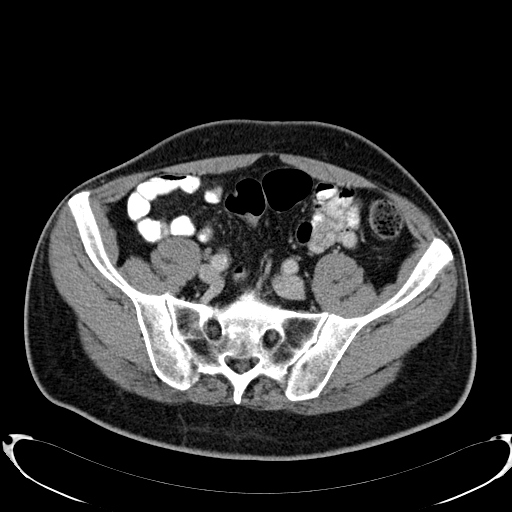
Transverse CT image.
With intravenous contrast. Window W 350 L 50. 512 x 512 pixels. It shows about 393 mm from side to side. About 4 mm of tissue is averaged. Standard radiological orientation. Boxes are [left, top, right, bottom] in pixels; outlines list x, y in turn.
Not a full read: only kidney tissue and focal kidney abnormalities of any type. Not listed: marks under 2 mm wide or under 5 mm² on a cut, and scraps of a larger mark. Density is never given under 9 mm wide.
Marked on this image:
The slice lies below the level of the kidneys, by roughly 8 cm; no kidney tissue is cut.